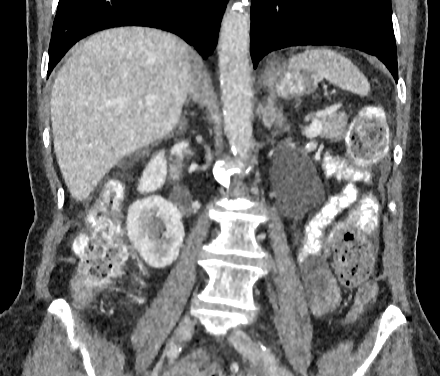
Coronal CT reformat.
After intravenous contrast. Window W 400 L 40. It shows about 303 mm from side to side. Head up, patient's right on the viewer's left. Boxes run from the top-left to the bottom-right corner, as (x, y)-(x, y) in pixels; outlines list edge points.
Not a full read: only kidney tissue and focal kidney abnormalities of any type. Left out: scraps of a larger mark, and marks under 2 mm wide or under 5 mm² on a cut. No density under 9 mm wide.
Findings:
Right kidney (125, 152)-(185, 270). The left kidney is not seen on this cut.
No focal abnormality is marked in the right kidney on this image.